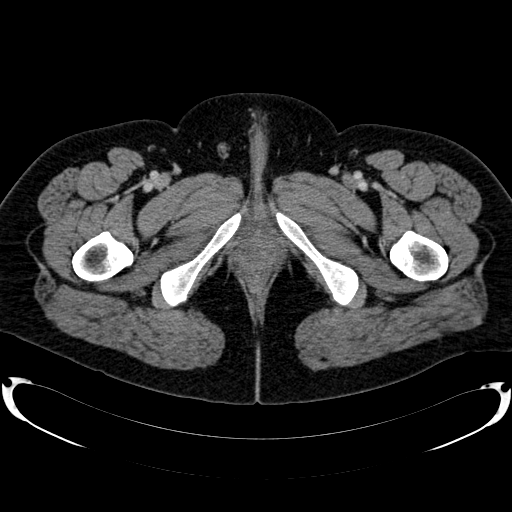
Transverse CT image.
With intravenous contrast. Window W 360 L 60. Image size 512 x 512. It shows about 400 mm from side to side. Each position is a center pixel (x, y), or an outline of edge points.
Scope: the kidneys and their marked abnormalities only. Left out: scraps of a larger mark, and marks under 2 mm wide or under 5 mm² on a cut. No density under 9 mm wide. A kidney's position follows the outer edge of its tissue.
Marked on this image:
The slice lies below the level of the kidneys, by roughly 24 cm; no kidney tissue is cut.